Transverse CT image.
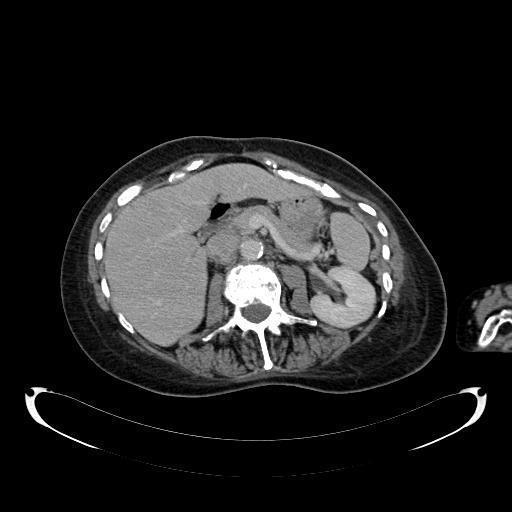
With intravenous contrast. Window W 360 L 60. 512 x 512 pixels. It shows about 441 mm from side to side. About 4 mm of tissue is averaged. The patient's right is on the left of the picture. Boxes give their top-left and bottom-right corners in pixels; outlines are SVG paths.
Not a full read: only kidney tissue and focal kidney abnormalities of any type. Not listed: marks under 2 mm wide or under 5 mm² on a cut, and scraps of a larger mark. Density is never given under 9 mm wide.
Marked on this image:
No right kidney on this image. The left renal parenchyma is at x1=308 y1=265 x2=378 y2=330, at the level of its middle third.
The left kidney shows no marked focal lesion here.